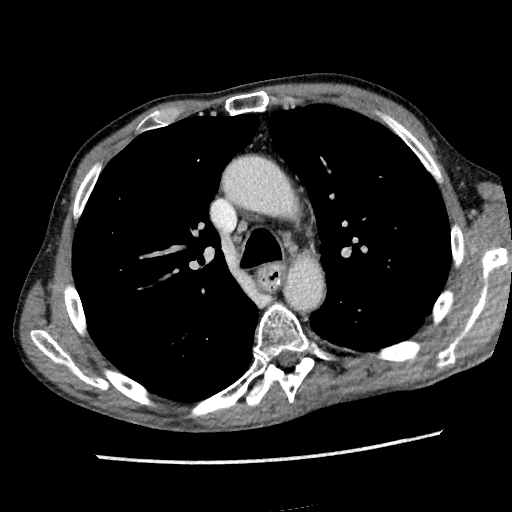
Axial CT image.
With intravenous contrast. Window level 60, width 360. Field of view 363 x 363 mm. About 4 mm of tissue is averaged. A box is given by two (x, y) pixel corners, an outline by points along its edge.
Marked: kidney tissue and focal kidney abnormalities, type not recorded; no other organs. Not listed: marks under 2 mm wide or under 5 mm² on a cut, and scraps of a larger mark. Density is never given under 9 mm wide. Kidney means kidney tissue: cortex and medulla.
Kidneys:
The slice lies above the level of the kidneys, by roughly 13 cm; no kidney tissue is cut.